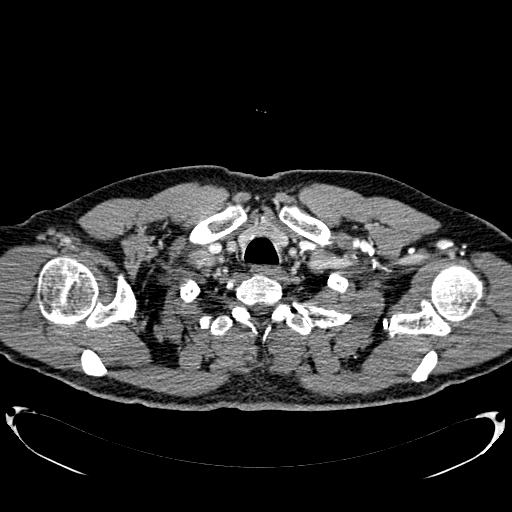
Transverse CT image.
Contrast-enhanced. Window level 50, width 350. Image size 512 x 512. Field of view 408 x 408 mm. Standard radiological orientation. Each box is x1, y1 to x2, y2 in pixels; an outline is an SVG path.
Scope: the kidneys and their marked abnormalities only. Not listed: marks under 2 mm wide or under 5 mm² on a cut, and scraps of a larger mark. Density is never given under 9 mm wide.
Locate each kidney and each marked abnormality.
This slice is about 30 cm above the level of the kidneys and shows no kidney.